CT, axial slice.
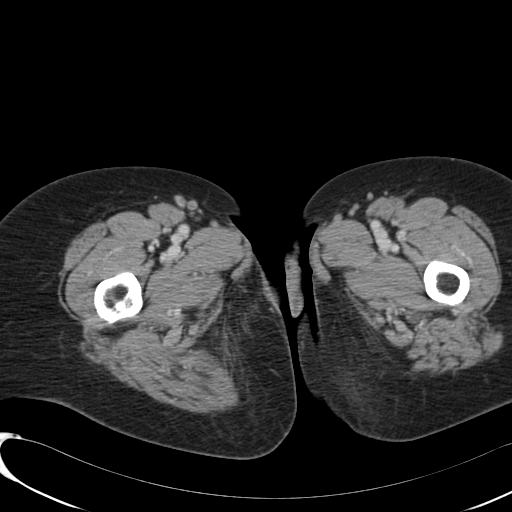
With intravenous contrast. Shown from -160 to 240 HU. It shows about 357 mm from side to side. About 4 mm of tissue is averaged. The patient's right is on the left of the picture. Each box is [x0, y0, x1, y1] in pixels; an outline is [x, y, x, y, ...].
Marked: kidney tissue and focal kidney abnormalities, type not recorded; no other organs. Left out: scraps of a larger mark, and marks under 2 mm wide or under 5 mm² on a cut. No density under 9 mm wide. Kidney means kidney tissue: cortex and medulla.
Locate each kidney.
This slice is roughly 24 cm below the level of the kidneys and shows no kidney.
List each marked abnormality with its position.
None.